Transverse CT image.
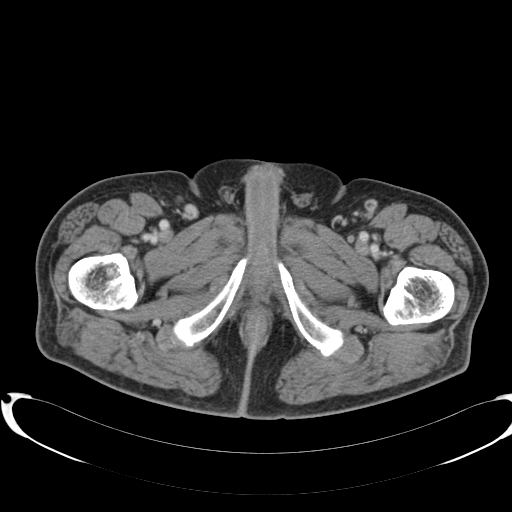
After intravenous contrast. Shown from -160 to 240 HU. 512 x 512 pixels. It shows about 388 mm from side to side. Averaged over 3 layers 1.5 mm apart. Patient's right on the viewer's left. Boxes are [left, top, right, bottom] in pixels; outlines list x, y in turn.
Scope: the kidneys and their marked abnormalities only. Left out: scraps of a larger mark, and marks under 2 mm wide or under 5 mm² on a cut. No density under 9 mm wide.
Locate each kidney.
No kidney is on this slice, which lies roughly 21 cm below the level of the kidneys.
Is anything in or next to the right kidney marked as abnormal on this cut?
No.
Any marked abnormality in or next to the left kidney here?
No.